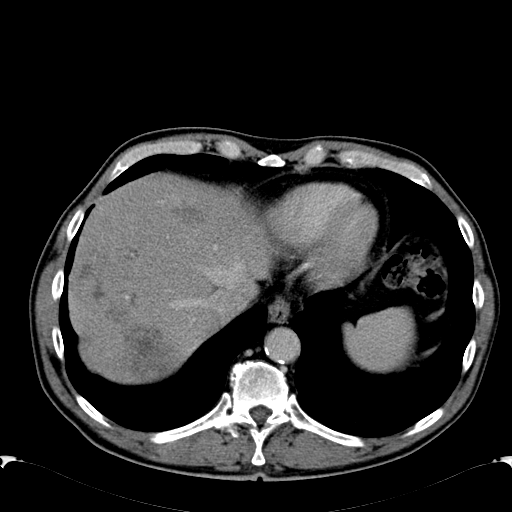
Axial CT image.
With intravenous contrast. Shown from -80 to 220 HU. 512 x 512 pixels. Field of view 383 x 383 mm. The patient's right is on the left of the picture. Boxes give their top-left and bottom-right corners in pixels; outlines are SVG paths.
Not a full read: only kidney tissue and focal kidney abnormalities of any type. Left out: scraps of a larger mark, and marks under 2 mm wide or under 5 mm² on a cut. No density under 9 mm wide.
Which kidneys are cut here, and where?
This slice is roughly 3 cm above the level of the kidneys and shows no kidney.
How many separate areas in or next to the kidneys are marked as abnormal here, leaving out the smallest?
None.